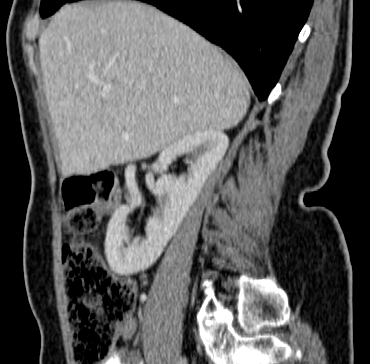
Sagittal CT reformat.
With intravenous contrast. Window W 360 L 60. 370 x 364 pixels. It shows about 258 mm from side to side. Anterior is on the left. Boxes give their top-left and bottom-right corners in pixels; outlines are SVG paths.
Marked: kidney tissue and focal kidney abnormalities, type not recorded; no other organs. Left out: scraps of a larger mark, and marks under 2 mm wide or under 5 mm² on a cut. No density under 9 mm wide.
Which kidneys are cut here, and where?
The right renal parenchyma is at x1=103 y1=127 x2=231 y2=275.
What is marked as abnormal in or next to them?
The right kidney shows no marked focal abnormality here.